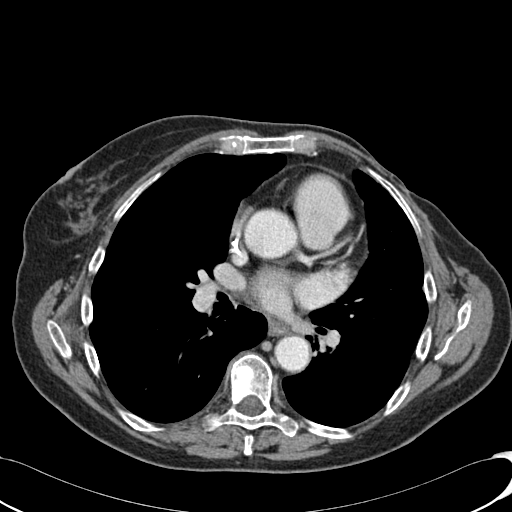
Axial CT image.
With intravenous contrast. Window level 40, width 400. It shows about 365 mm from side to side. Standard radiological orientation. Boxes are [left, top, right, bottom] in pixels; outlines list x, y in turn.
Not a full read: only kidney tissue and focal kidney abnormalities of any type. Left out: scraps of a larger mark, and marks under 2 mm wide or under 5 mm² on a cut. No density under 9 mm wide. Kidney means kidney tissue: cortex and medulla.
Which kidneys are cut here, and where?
This slice is about 10 cm above the level of the kidneys and shows no kidney.
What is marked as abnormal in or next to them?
None.